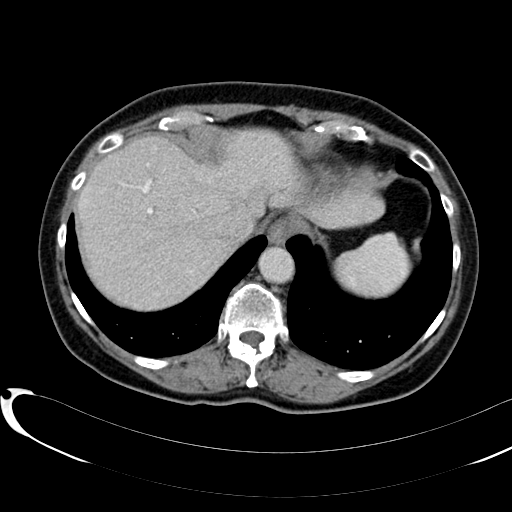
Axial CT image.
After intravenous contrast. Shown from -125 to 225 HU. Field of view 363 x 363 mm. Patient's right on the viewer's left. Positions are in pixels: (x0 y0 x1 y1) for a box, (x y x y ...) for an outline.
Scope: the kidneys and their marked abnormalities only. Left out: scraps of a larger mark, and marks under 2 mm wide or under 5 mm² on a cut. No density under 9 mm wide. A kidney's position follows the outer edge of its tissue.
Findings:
The slice lies above the level of the kidneys, by roughly 3 cm; no kidney tissue is cut.